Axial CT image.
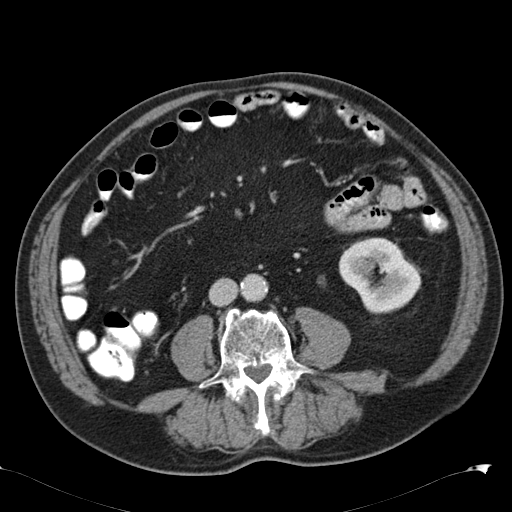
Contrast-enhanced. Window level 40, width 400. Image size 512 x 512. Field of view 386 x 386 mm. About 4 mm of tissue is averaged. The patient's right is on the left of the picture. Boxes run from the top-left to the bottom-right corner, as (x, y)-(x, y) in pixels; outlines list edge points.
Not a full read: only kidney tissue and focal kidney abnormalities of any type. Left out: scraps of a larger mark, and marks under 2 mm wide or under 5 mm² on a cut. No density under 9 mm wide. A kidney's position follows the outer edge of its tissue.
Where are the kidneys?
The right renal fossa holds no kidney. Left kidney tissue: outline (377, 238) (389, 240) (397, 245) (401, 249) (405, 259) (414, 265) (420, 276) (420, 287) (416, 291) (414, 297) (401, 308) (385, 313) (370, 312) (363, 304) (358, 291) (350, 287) (342, 279) (340, 272) (340, 260) (346, 249) (351, 247) (353, 244) (360, 243) (361, 241), at the level of its lower pole.
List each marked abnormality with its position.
No lesion is recorded in the left kidney on this cut.